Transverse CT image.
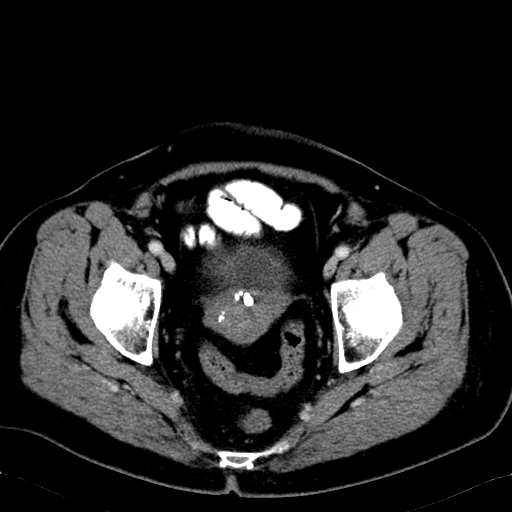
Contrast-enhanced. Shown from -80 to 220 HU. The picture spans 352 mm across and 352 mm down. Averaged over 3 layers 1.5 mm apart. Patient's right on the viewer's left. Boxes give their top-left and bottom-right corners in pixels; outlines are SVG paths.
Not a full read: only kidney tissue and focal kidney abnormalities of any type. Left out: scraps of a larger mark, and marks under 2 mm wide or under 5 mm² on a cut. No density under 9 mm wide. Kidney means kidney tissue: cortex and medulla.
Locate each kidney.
No kidney is on this slice, which lies roughly 13 cm below the level of the kidney.
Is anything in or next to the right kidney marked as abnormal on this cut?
No.
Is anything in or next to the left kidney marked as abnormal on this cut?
No.